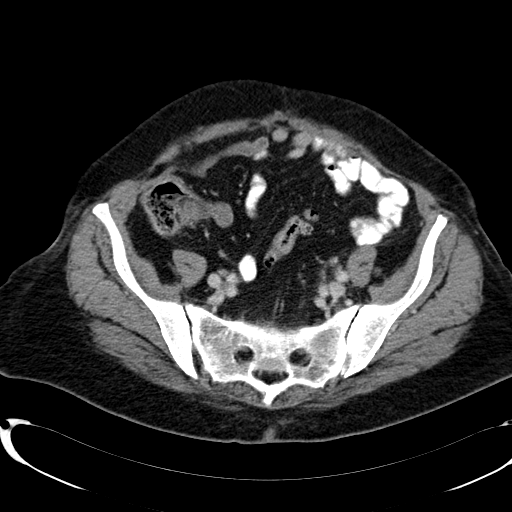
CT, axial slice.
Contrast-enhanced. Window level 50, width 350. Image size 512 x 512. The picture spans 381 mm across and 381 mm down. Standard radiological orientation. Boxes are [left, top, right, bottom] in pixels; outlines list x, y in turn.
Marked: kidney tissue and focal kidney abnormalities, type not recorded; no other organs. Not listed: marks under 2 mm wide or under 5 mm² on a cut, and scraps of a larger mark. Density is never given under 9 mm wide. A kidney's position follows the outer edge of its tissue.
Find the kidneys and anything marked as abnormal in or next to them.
The slice lies below the level of the kidneys, by roughly 7 cm; no kidney tissue is cut.